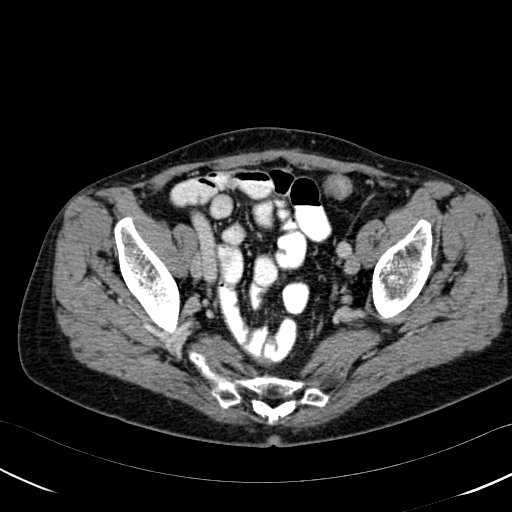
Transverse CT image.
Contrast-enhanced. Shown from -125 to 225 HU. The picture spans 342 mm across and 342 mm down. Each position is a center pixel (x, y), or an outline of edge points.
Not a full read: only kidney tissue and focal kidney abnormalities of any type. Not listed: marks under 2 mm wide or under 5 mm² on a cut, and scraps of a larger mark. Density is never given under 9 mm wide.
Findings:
The slice lies below the level of the kidneys, by roughly 9 cm; no kidney tissue is cut.